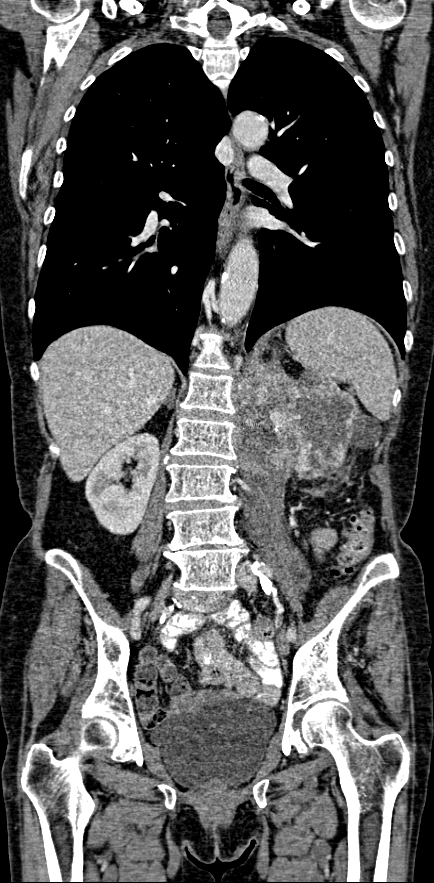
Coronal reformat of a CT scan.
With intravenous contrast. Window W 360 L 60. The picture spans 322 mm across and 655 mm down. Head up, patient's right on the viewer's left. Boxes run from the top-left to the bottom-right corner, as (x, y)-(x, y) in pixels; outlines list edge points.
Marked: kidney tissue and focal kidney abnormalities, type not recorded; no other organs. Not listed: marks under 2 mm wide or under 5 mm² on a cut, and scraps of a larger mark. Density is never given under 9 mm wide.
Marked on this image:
Right kidney (83, 431)-(162, 537). The left renal fossa holds no kidney.
Right renal focal abnormality, at (92, 488)-(101, 495); only its edge is cut here.